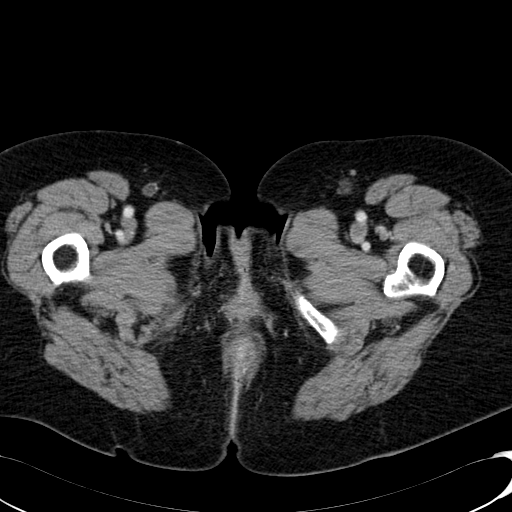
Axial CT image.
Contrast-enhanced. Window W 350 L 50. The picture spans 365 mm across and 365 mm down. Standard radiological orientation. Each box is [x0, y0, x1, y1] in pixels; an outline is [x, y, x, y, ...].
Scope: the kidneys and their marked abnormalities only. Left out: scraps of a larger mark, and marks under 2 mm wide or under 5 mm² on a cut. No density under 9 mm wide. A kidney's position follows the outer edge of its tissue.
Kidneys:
The slice lies below the level of the kidneys, by roughly 21 cm; no kidney tissue is cut.